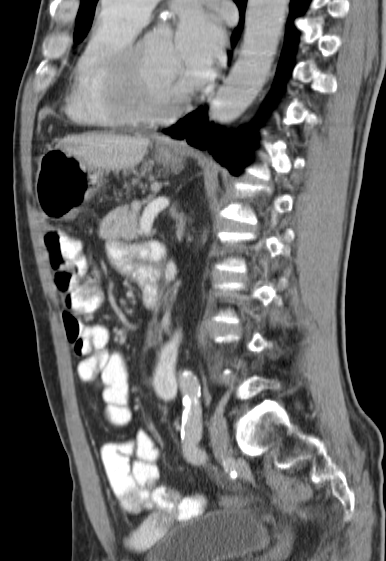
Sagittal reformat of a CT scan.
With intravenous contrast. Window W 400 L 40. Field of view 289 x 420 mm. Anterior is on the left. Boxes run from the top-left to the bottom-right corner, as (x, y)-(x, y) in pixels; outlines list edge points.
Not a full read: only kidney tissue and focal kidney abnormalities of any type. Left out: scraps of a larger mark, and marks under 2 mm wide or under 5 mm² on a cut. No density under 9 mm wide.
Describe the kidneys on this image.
Left kidney tissue: outline (173, 335) (179, 335) (180, 338) (176, 364) (178, 389) (177, 395) (174, 400) (171, 402) (164, 402) (158, 397) (153, 389) (154, 369) (159, 359) (159, 354) (161, 352) (160, 349) (163, 349) (166, 346).
No focal abnormality is marked in the left kidney on this image.